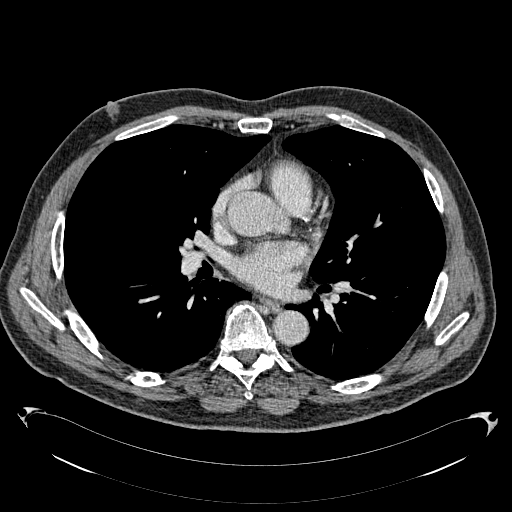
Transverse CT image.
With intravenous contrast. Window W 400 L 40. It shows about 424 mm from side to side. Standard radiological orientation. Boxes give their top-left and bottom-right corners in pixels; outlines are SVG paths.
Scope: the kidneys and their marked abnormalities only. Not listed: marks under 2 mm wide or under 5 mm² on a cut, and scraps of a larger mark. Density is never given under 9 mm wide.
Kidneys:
This slice is about 13 cm above the level of the kidney and shows no kidney.